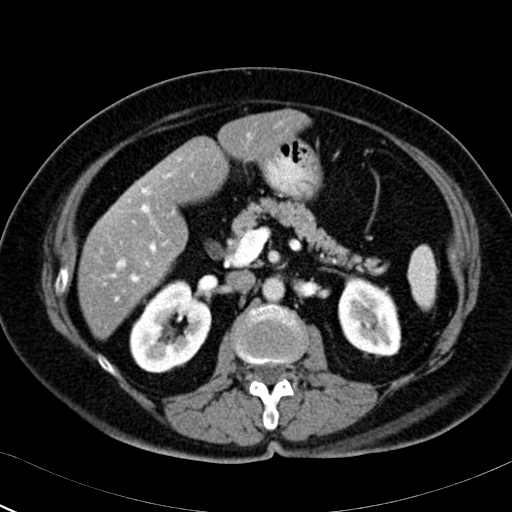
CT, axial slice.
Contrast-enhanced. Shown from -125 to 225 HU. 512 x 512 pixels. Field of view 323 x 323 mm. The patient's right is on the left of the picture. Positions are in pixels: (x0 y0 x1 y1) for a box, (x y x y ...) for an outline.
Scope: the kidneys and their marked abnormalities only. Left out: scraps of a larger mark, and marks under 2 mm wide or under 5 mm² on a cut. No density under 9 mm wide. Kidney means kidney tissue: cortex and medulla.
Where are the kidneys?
The right renal parenchyma is at (130 281 213 375). Left kidney (338 278 401 357), at the level of its upper third.
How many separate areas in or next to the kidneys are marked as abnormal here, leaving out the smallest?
None.
No abnormality is recorded in either kidney on this cut.